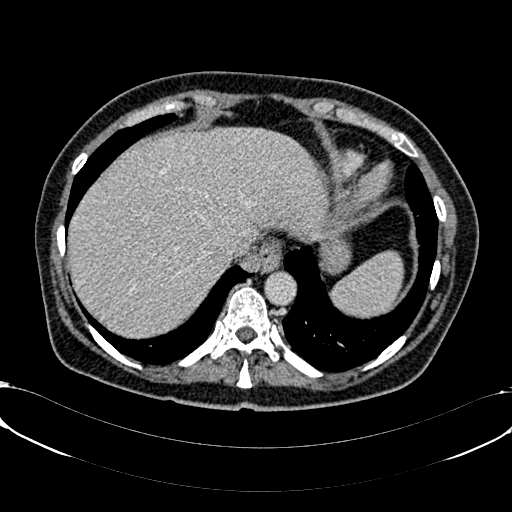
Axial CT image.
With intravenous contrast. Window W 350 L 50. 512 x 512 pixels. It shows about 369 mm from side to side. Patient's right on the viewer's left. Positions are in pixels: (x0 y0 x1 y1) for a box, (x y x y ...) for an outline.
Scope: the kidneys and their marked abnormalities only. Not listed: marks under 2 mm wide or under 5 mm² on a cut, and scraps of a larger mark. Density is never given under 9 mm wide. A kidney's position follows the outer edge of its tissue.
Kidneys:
The slice lies above the level of the kidneys, by about 4 cm; no kidney tissue is cut.